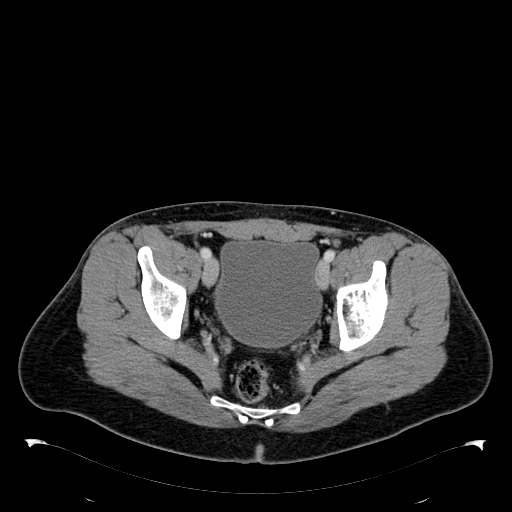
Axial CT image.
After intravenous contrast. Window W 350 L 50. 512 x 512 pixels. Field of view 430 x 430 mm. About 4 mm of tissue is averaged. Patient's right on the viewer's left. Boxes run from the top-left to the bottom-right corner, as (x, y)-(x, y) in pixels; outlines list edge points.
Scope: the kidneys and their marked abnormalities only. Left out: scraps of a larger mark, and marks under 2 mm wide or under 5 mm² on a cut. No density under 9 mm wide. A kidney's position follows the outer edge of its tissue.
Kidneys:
No kidney is on this slice, which lies roughly 17 cm below the level of the kidneys.